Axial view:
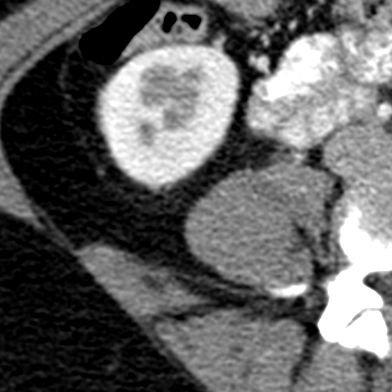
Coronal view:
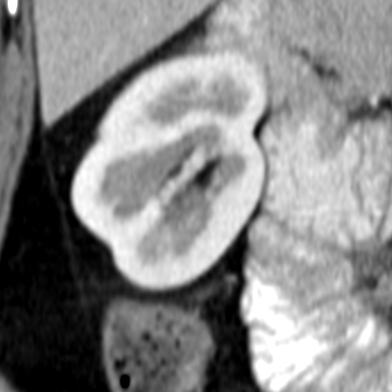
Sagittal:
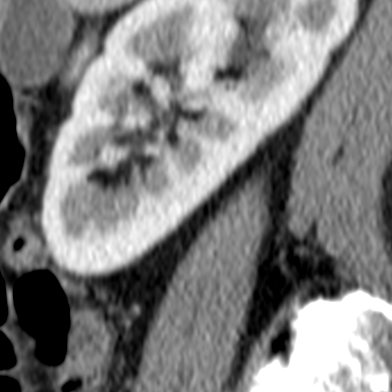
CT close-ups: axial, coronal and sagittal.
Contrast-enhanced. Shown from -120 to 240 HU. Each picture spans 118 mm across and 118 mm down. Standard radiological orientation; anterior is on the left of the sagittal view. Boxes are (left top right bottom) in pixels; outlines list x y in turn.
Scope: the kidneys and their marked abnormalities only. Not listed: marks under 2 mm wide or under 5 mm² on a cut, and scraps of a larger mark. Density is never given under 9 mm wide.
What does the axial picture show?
Right kidney tissue: outline (175 46 207 46 219 51 231 61 238 74 233 113 222 140 197 168 171 182 143 182 129 175 109 152 102 132 102 117 99 113 99 102 106 81 127 62 135 60 141 53 147 53 155 48 173 48), cut through its lower pole.
No lesion is recorded in the right kidney on this cut.
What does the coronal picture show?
Right kidney tissue: outline (198 54 241 56 258 73 263 81 263 103 254 124 253 133 258 143 265 178 260 189 257 205 243 223 227 250 203 274 187 285 175 286 169 290 146 290 134 285 120 271 110 248 88 228 74 207 71 198 72 185 88 152 96 141 111 104 125 86 152 67 170 60).
The right kidney shows no marked lesion here.
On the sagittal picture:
Right kidney tissue: outline (146 0 359 0 359 11 354 24 341 43 327 58 325 67 316 84 301 104 285 121 266 136 237 168 182 222 141 255 114 270 104 274 76 274 69 271 57 258 42 230 44 191 48 169 53 157 58 131 71 117 78 87 87 67 98 60 105 52 110 32 115 26 134 7) (cut off by the picture's edge).
The right kidney shows no marked lesion here.